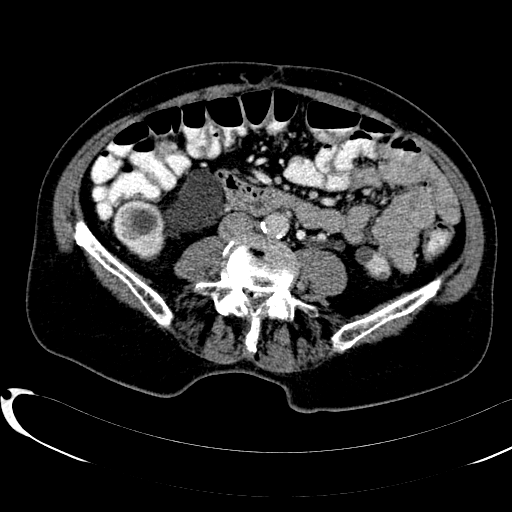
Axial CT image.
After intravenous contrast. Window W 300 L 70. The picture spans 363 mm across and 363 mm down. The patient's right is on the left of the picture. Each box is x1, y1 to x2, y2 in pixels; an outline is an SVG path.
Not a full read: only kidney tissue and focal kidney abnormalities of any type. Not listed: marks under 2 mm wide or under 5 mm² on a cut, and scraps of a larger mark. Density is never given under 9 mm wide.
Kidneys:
Right kidney tissue: x1=113 y1=200 x2=165 y2=257. Left kidney tissue: x1=362 y1=249 x2=393 y2=283, at the level of its lower pole.
| Finding and side | Description | Size on this cut | Attenuation | Position |
|---|---|---|---|---|
| abnormality, left kidney | anteromedial part | 14 by 12 mm | mean about 25 HU, darker than the nearby kidney tissue (about 115 HU) | x1=355 y1=246 x2=375 y2=266 |
| abnormality, left kidney | - | 6 by 4 mm | - | x1=379 y1=271 x2=388 y2=279 |
No focal abnormality is marked in the right kidney on this image.